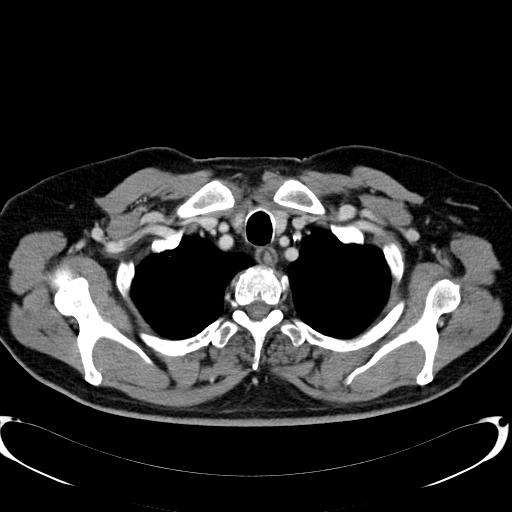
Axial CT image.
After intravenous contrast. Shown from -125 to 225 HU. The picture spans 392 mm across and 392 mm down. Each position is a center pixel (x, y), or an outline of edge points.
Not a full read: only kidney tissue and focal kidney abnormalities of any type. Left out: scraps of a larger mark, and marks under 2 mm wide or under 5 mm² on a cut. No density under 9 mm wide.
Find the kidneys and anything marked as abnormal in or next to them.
This slice is roughly 25 cm above the level of the kidneys and shows no kidney.